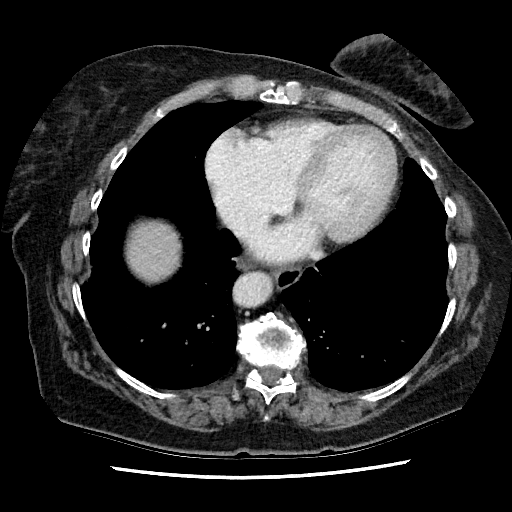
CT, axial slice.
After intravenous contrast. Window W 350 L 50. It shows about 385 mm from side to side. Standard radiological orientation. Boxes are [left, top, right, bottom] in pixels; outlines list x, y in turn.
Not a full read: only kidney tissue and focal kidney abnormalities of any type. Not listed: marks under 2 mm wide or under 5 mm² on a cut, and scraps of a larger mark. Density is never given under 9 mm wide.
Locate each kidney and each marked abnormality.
The slice lies above the level of the kidneys, by less than 3 cm; no kidney tissue is cut.